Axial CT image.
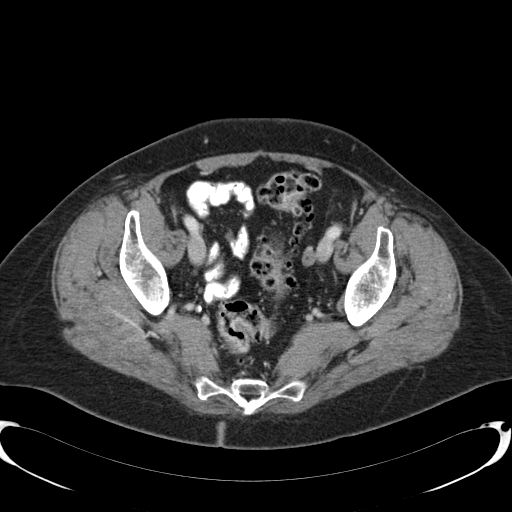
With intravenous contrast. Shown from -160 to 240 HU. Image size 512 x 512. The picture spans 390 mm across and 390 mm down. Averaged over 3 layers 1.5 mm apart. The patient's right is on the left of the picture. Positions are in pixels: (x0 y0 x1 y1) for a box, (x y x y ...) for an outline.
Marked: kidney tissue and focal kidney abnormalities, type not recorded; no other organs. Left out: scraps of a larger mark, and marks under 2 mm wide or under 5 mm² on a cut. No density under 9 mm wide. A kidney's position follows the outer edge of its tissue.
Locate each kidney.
The slice lies below the level of the kidney, by about 12 cm; no kidney tissue is cut.
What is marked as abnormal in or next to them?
None.